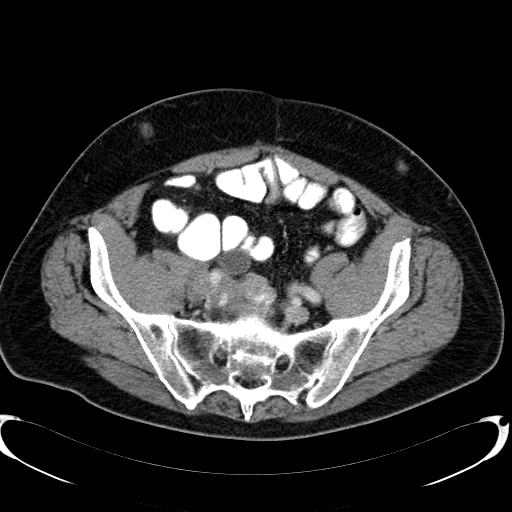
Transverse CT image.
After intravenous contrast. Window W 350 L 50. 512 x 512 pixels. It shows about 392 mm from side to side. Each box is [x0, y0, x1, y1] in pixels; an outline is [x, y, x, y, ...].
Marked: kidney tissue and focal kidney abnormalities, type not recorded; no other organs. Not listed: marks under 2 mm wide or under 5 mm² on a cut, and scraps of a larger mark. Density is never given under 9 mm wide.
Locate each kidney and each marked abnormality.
No kidney is on this slice, which lies roughly 7 cm below the level of the kidneys.